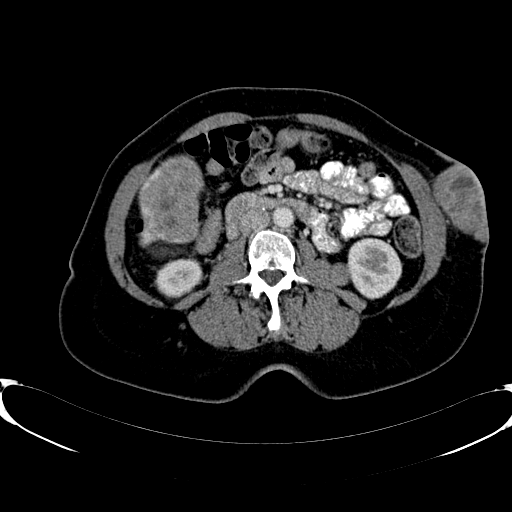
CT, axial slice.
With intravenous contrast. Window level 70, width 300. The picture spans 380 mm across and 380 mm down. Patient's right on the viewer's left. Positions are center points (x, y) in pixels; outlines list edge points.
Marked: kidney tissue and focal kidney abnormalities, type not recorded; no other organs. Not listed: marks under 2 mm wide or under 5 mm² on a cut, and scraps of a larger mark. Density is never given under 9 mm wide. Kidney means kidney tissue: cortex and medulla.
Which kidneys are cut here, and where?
Right kidney tissue: outline (179, 259) (197, 260) (201, 265) (203, 275) (201, 282) (193, 290) (180, 296) (179, 298) (170, 298) (169, 296) (166, 296) (159, 291) (158, 285) (156, 284) (156, 278) (158, 277) (159, 269) (161, 269) (170, 261), at the level of its lower third. Left kidney tissue: outline (362, 238) (379, 238) (385, 243) (388, 243) (395, 249) (397, 255) (399, 256) (400, 262) (402, 263) (402, 275) (400, 276) (400, 279) (397, 281) (396, 286) (388, 294) (382, 296) (381, 298) (366, 298) (354, 287) (352, 280) (349, 276) (349, 249) (354, 243) (361, 240); the slice crosses its lower third.
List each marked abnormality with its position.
No focal abnormality is recorded in either kidney on this cut.